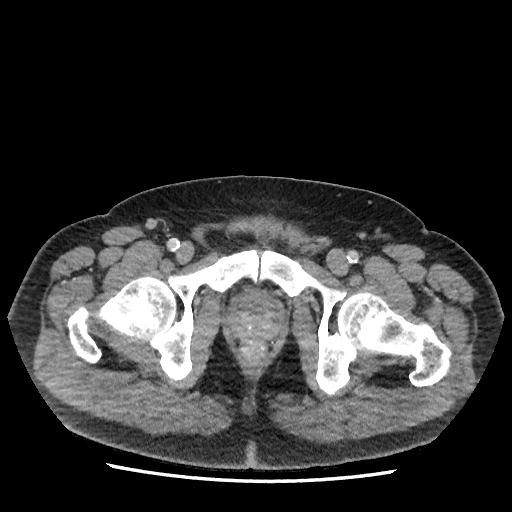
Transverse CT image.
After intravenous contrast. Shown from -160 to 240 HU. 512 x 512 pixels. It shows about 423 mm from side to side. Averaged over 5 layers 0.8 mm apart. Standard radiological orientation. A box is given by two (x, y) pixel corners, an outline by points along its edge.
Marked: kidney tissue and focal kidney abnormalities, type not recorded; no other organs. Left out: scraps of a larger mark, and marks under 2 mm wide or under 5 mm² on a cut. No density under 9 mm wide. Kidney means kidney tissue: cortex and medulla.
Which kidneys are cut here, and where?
This slice is about 15 cm below the level of the kidneys and shows no kidney.
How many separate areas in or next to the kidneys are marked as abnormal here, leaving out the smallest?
None.